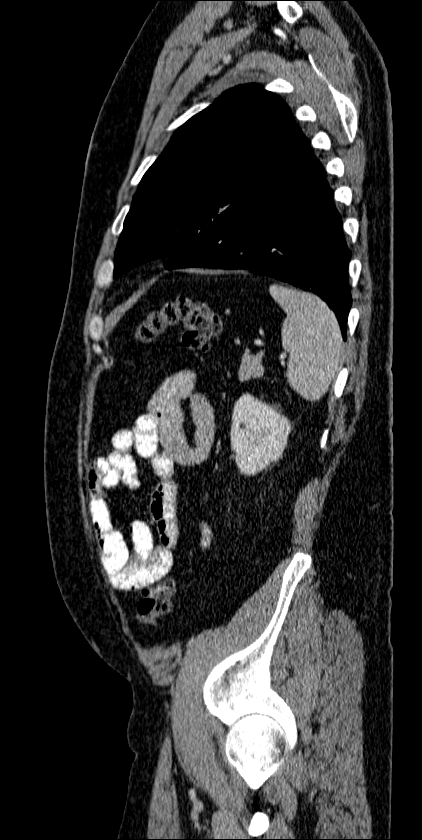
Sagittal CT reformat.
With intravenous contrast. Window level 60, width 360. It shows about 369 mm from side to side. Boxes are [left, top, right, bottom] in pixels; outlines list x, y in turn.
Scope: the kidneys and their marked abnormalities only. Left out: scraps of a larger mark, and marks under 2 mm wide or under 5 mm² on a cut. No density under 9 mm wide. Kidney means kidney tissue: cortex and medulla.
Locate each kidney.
The left renal parenchyma is at [229, 394, 291, 475].
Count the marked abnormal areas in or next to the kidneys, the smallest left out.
One.
7 by 6 mm lesion of the left kidney, anterior part, at [238, 421, 247, 430].